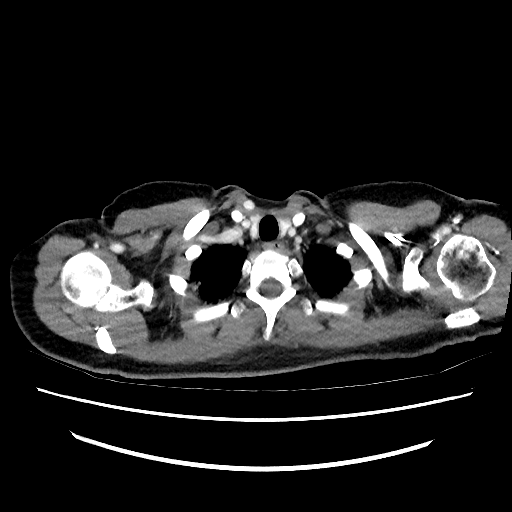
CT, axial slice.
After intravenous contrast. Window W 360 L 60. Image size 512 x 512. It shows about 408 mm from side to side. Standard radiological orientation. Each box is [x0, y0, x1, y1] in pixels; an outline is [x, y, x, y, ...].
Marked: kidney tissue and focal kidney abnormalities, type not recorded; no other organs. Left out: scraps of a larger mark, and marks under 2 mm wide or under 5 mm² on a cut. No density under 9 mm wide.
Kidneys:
The slice lies above the level of the kidneys, by roughly 25 cm; no kidney tissue is cut.